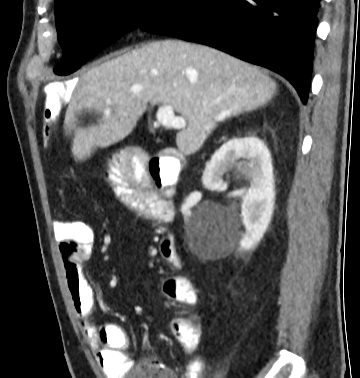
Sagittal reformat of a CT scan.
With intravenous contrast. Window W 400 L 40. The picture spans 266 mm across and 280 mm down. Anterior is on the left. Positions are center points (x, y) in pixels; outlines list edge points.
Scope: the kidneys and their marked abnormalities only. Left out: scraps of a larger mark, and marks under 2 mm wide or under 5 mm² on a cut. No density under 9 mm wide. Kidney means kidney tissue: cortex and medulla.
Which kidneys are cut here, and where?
Right kidney tissue: outline (243, 136) (256, 136) (265, 145) (270, 153) (270, 157) (272, 160) (274, 180) (273, 214) (268, 229) (264, 236) (259, 243) (251, 250) (242, 249) (241, 247) (242, 239) (246, 232) (246, 229) (243, 223) (243, 204) (246, 192) (250, 186) (249, 179) (235, 169) (233, 169) (224, 176) (223, 184) (216, 189) (205, 188) (202, 181) (205, 166) (215, 152) (232, 138) (239, 138).
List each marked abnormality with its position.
No focal abnormality is recorded in the right kidney on this cut.